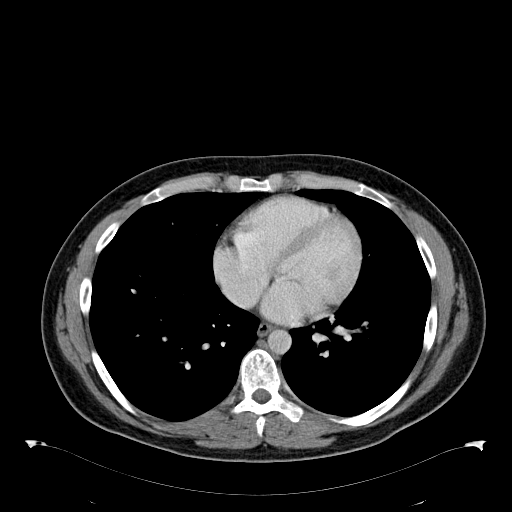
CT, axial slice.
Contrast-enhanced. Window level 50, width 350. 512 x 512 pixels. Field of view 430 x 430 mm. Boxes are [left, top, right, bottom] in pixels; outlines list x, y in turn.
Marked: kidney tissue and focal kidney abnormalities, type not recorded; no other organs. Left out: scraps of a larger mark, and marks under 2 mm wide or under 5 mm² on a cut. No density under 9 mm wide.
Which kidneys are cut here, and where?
The slice lies above the level of the kidneys, by roughly 10 cm; no kidney tissue is cut.
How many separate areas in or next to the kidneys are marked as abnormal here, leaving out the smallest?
None.